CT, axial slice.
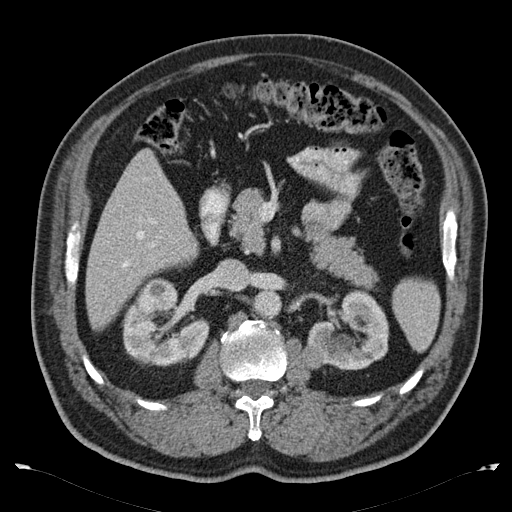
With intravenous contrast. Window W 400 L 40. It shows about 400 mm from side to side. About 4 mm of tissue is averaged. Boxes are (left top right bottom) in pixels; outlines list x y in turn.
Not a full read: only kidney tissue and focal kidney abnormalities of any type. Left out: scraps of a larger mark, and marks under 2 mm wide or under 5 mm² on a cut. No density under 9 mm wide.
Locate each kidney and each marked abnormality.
Right kidney tissue: outline (162 281 167 281 170 285 174 287 178 297 177 302 172 308 167 310 164 309 163 311 158 310 154 313 154 315 151 318 151 320 155 325 155 330 151 334 151 337 156 344 163 342 166 339 177 337 179 333 188 325 194 323 195 321 205 321 209 326 209 334 207 335 204 346 201 348 195 357 189 358 187 354 179 362 165 366 155 364 149 365 143 357 140 356 134 360 125 347 124 341 125 315 130 310 132 305 140 305 138 299 140 297 138 294 140 293 142 288 145 287 146 284 153 282 150 288 150 291 154 295 158 295 160 297 161 296 166 291 166 287), at the level of its interpolar region. Left kidney tissue: outline (352 292 362 292 369 295 376 301 379 306 388 326 388 352 383 357 367 367 348 370 333 365 324 364 322 352 317 347 308 345 308 341 310 332 316 324 323 322 334 322 337 333 334 334 334 339 329 341 327 344 330 359 333 357 338 348 344 346 349 347 350 345 358 347 363 342 366 337 363 329 358 323 348 322 343 319 341 313 345 298).
- Abnormality of the right kidney, at (134 299 141 307); seen only at its margin on this cut.
- Right renal abnormality, at (136 355 148 365); seen only at its margin on this cut.
- The right kidney has an abnormality of 6 x 5 mm, at (149 350 158 359).
- 13 x 12 mm abnormality of the right kidney, anterior part, at (149 281 167 298); mean about 35 HU, hypodense to the adjacent parenchyma (115 HU).
- Abnormality of the right kidney, posteromedial part, 7 x 4 mm, at (181 353 190 363).
- The left kidney has an abnormality of 20 x 17 mm, posteromedial part, at (301 344 325 370); average density 65 HU.
- Abnormality of the left kidney, 23 x 12 mm, at (326 334 352 360); attenuation near 10 HU, hypodense to the adjacent parenchyma (60 HU).